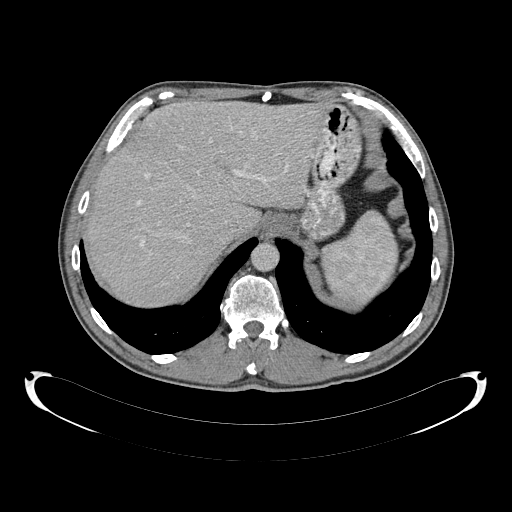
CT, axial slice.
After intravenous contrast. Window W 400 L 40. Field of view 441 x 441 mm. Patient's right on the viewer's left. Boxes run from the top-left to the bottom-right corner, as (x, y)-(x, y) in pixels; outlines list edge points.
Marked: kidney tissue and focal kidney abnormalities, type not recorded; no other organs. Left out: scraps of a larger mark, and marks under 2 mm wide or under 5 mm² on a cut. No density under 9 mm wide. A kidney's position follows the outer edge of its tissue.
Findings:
No kidney is on this slice, which lies about 3 cm above the level of the kidneys.